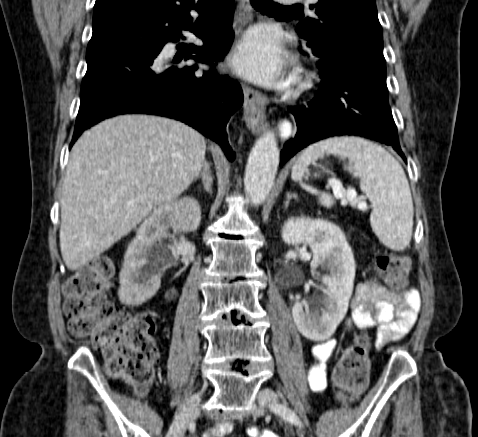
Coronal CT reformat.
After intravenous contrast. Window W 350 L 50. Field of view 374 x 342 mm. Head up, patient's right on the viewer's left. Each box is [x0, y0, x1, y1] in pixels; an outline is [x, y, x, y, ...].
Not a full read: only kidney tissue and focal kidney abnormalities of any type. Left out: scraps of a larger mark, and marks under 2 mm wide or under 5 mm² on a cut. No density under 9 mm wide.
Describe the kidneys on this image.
Right kidney tissue: [117, 195, 203, 308]. The left renal parenchyma is at [279, 214, 358, 343].
No focal abnormality is recorded in either kidney on this cut.